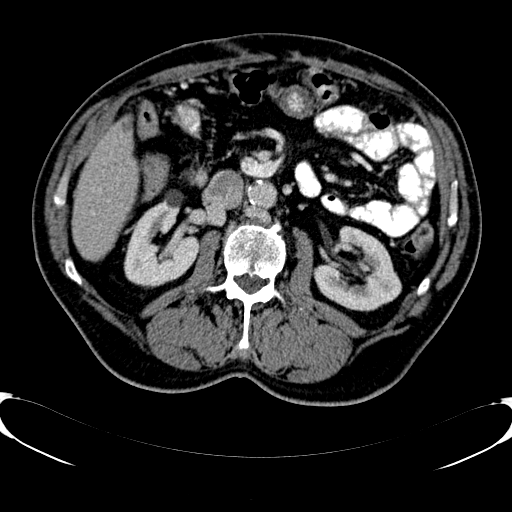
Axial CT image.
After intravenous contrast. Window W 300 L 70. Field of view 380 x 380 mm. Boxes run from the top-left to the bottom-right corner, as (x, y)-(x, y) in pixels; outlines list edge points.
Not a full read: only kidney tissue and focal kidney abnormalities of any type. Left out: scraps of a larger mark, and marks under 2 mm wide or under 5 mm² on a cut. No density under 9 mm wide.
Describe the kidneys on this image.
Right kidney tissue: outline (164, 202) (170, 207) (178, 207) (178, 214) (175, 223) (171, 226) (167, 233) (160, 234) (157, 231) (156, 233) (153, 240) (159, 246) (155, 255) (157, 263) (163, 264) (167, 260) (172, 258) (175, 255) (179, 242) (183, 238) (189, 236) (199, 241) (199, 253) (197, 254) (197, 258) (188, 270) (176, 280) (162, 282) (157, 284) (157, 286) (141, 285) (134, 283) (129, 280) (125, 275) (125, 261) (129, 238) (131, 241) (132, 238) (132, 232) (142, 215) (156, 204) (163, 204), cut through its mid portion. Left kidney tissue: outline (344, 227) (359, 229) (366, 235) (371, 236) (382, 242) (387, 247) (391, 257) (392, 267) (396, 270) (398, 277) (402, 283) (402, 290) (400, 295) (391, 303) (368, 311) (358, 311) (348, 308) (332, 300) (325, 296) (319, 290) (314, 275) (314, 268) (317, 265) (330, 265) (338, 268) (342, 272) (342, 277) (353, 284) (365, 286) (371, 283) (371, 280) (368, 275) (369, 264) (366, 256) (357, 246) (346, 245) (341, 241) (340, 232); the slice crosses its mid portion.
15 x 15 mm abnormality of the right kidney, anterior part, at (164, 188)-(185, 209); average density 10 HU, close to water in density.
The left kidney shows no marked abnormality here.